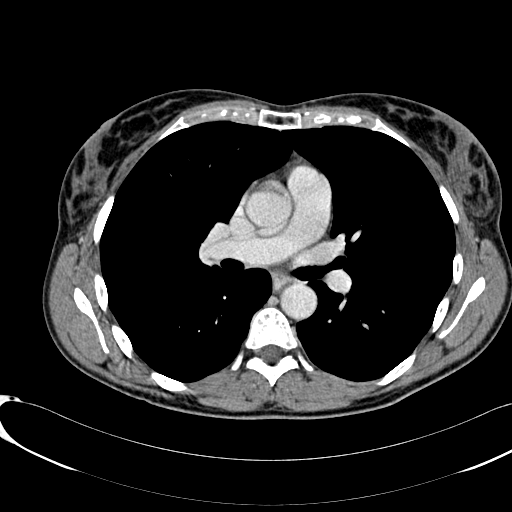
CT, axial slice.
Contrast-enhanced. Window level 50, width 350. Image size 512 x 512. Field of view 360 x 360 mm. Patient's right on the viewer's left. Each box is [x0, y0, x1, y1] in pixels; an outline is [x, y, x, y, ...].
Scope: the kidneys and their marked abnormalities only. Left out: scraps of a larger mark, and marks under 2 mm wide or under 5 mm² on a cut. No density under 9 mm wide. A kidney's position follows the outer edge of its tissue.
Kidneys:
This slice is about 12 cm above the level of the kidneys and shows no kidney.